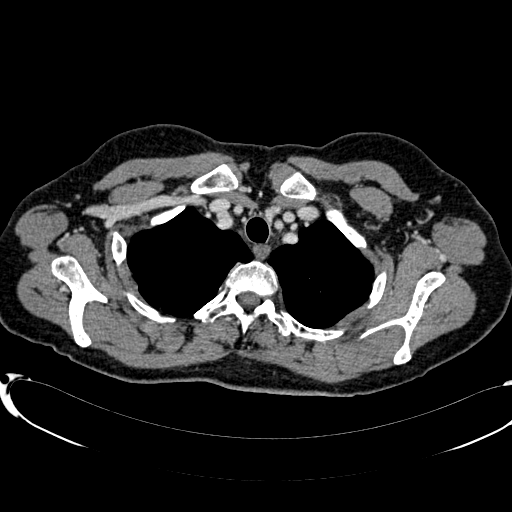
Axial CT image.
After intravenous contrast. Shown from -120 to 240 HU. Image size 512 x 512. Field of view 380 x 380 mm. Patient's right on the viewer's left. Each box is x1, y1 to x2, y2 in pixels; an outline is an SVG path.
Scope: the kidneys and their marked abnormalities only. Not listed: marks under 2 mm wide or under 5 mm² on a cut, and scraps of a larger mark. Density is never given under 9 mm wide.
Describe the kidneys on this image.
The slice lies above the level of the kidneys, by about 27 cm; no kidney tissue is cut.